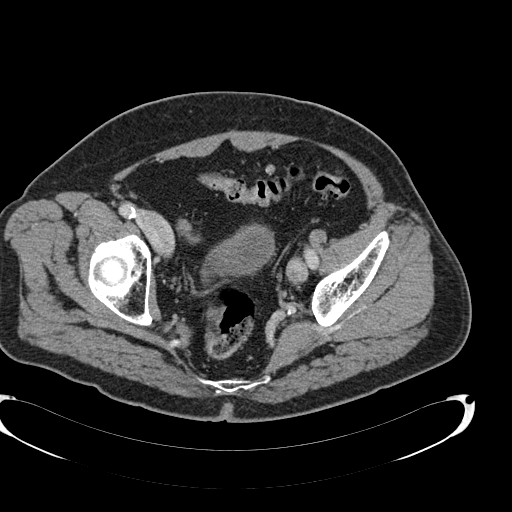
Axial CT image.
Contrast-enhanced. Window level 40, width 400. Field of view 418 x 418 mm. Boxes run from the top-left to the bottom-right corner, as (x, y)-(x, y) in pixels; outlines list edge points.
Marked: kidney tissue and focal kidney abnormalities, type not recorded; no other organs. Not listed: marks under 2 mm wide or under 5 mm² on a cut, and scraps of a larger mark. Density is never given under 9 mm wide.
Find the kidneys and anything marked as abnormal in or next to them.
The slice lies below the level of the kidneys, by roughly 11 cm; no kidney tissue is cut.